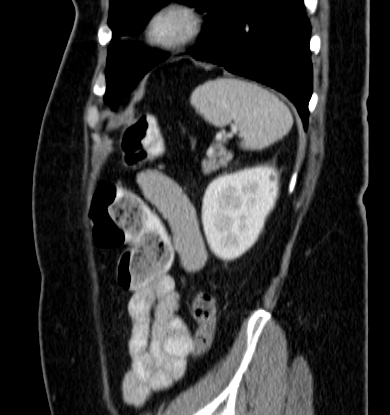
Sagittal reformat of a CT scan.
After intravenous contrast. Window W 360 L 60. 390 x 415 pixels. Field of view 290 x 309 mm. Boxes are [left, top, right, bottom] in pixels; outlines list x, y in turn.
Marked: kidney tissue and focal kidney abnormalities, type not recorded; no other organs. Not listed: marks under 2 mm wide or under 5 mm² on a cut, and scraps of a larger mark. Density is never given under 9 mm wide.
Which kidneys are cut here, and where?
Left kidney tissue: [200, 164, 281, 264].
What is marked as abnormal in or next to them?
0.5 x 0.4 cm focal lesion of the left kidney, posterior part, at [269, 173, 276, 182].